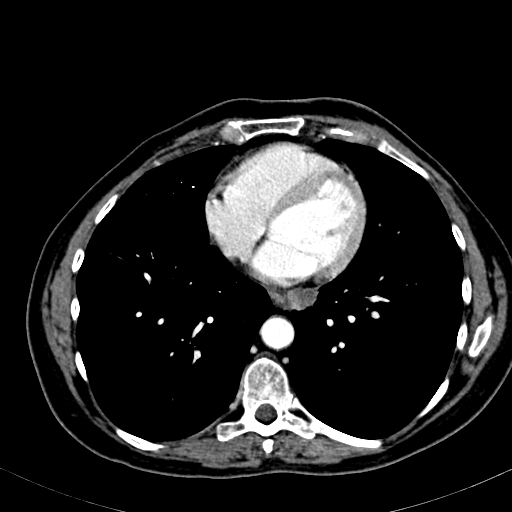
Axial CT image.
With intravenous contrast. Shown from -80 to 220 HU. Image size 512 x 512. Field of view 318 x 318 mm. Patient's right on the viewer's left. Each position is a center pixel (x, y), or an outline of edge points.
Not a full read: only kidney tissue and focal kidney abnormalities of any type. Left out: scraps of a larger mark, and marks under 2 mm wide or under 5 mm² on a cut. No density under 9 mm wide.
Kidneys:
The slice lies above the level of the kidneys, by roughly 9 cm; no kidney tissue is cut.